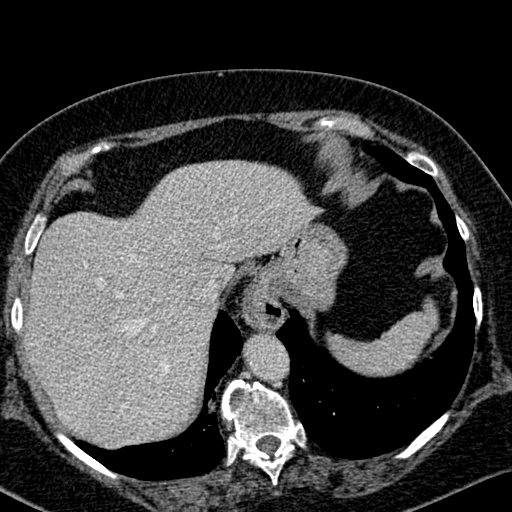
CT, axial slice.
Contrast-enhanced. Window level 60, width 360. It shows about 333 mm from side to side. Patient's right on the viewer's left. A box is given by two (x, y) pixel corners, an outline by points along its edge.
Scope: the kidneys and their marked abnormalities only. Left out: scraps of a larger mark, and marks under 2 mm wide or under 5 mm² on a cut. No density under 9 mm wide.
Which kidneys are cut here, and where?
The slice lies above the level of the kidneys, by about 4 cm; no kidney tissue is cut.
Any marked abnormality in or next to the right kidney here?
No.
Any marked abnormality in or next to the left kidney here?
No.